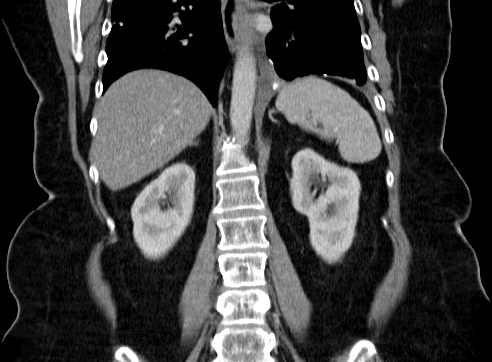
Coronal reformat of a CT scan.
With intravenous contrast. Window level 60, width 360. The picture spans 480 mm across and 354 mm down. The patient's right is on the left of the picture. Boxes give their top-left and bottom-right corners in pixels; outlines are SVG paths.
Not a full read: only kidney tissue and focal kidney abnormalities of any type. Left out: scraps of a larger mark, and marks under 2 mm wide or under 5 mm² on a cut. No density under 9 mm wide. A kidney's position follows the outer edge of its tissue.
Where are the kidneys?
The right renal parenchyma is at x1=130 y1=161 x2=197 y2=259. The left renal parenchyma is at x1=289 y1=147 x2=363 y2=263.
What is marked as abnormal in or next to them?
No focal abnormality is marked in either kidney on this image.